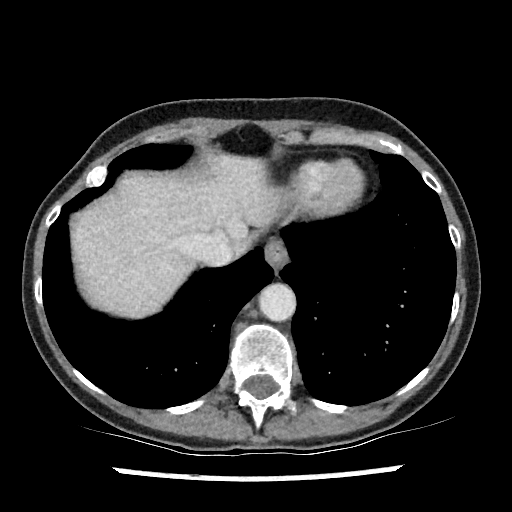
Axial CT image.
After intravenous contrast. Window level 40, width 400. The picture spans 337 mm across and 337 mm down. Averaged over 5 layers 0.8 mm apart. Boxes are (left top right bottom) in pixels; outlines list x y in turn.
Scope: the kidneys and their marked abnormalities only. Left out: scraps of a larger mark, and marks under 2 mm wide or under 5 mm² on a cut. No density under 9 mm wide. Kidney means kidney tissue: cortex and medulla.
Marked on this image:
No kidney is on this slice, which lies about 3 cm above the level of the kidneys.